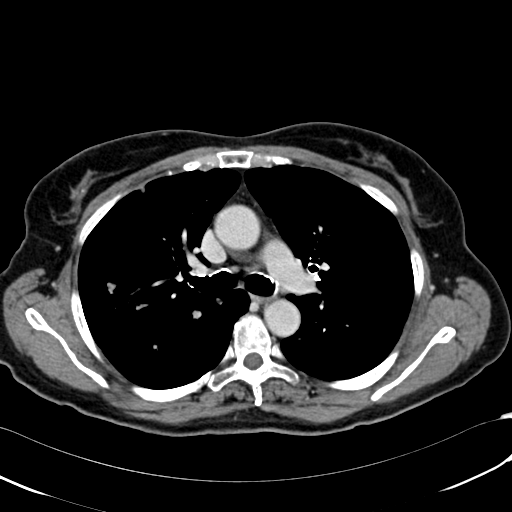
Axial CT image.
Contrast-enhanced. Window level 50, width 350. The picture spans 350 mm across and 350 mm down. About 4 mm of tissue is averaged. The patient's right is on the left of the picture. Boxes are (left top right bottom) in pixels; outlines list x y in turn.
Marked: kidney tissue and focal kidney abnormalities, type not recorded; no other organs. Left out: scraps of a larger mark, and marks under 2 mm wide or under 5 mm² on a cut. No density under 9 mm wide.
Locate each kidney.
The slice lies above the level of the kidneys, by about 17 cm; no kidney tissue is cut.
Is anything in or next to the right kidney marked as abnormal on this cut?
No.
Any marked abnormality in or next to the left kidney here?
No.